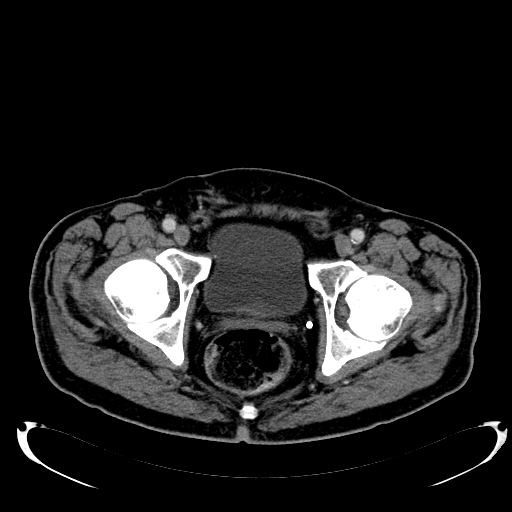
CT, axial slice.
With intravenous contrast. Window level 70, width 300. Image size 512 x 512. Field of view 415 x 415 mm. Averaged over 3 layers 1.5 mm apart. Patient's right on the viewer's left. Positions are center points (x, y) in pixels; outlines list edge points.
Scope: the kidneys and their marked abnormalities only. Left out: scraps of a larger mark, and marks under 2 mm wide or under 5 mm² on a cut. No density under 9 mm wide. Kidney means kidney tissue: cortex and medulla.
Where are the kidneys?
No kidney is on this slice, which lies roughly 16 cm below the level of the kidneys.
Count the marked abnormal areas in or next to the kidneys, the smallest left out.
None.